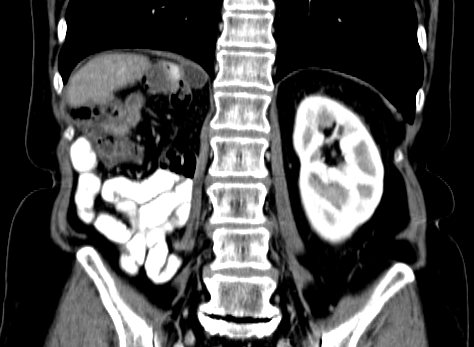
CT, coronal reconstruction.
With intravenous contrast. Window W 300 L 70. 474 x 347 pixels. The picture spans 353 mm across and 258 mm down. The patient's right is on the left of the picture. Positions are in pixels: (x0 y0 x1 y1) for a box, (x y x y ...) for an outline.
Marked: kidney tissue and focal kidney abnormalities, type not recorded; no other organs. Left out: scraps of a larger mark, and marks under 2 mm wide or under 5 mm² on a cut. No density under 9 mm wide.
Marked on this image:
The right kidney is absent. Left kidney (292 93 386 244).
No focal abnormality is marked in the left kidney on this image.